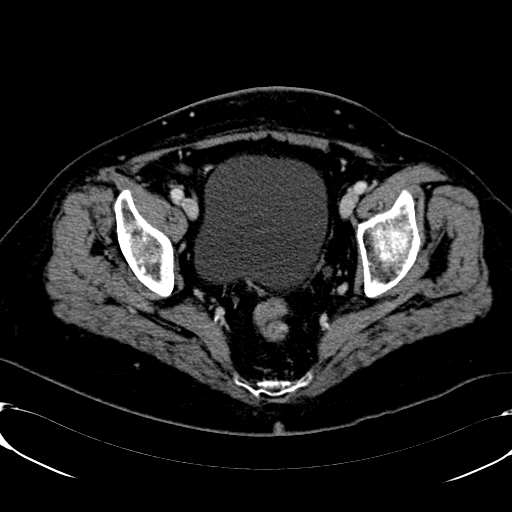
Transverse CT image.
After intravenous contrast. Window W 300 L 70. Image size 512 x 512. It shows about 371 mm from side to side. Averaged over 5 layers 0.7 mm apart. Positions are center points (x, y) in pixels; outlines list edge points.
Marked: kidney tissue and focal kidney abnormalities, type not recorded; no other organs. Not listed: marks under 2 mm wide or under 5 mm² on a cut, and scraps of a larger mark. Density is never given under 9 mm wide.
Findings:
This slice is roughly 13 cm below the level of the kidneys and shows no kidney.